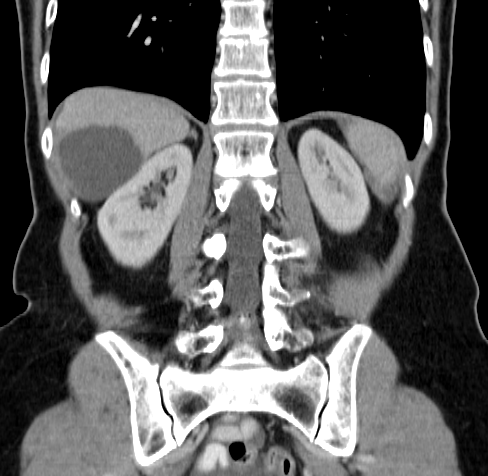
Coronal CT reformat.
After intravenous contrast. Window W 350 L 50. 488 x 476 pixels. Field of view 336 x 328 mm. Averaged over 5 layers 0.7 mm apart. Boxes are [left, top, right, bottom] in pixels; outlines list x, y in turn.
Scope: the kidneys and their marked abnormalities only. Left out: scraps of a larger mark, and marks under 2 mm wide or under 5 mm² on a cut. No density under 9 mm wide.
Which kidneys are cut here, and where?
Right kidney tissue: outline [173, 144, 183, 144, 187, 146, 192, 156, 192, 174, 186, 187, 180, 210, 172, 227, 159, 248, 146, 262, 143, 263, 144, 265, 141, 267, 132, 267, 118, 260, 108, 247, 98, 227, 99, 211, 112, 194, 128, 182, 152, 157]. Left kidney tissue: outline [311, 129, 318, 129, 328, 135, 350, 155, 360, 168, 360, 173, 364, 179, 366, 192, 369, 198, 368, 210, 366, 216, 363, 219, 363, 223, 358, 228, 350, 232, 342, 232, 339, 229, 333, 229, 330, 227, 321, 215, 321, 212, 317, 208, 317, 205, 313, 200, 304, 181, 304, 174, 300, 163, 298, 149, 302, 135, 306, 131].
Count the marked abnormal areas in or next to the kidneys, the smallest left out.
None to list on this cut.
No lesion is recorded in the right kidney on this cut.